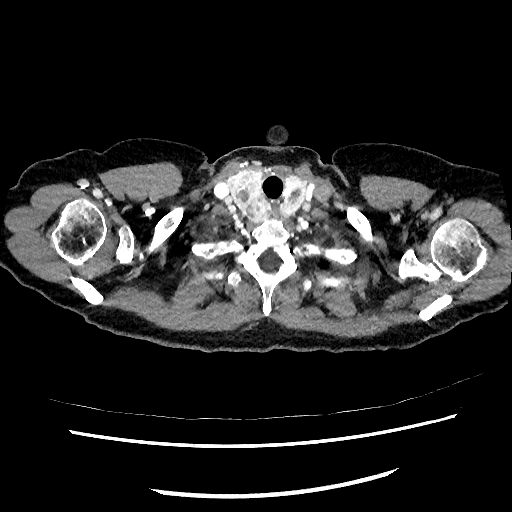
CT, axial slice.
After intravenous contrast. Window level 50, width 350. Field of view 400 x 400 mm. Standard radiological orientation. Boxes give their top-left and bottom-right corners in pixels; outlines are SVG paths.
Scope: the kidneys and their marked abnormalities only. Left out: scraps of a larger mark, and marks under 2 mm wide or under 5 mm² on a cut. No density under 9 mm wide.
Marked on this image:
This slice is about 24 cm above the level of the kidneys and shows no kidney.